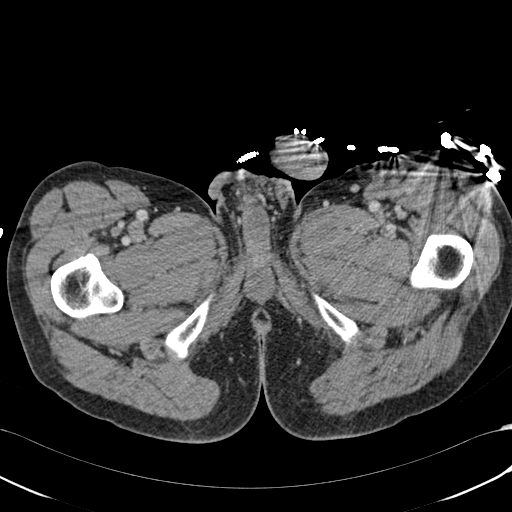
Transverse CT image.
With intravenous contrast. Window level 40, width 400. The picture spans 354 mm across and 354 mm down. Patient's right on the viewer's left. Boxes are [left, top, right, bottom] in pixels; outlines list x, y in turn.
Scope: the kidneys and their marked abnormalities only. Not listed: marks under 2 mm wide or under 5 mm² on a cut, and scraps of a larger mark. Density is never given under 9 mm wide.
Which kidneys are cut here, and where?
The slice lies below the level of the kidneys, by roughly 24 cm; no kidney tissue is cut.
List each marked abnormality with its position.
None.